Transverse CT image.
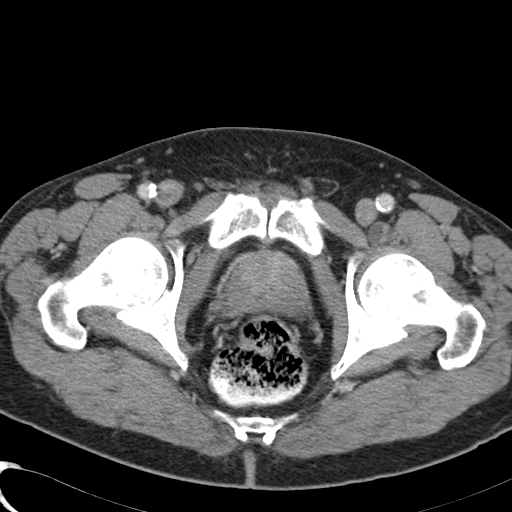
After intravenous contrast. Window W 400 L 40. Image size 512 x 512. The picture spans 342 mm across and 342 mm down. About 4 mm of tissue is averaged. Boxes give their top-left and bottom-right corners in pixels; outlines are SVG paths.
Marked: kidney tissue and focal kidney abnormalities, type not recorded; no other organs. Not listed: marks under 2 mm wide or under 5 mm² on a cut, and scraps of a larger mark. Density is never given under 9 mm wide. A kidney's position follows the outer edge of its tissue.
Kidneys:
The slice lies below the level of the kidneys, by roughly 16 cm; no kidney tissue is cut.